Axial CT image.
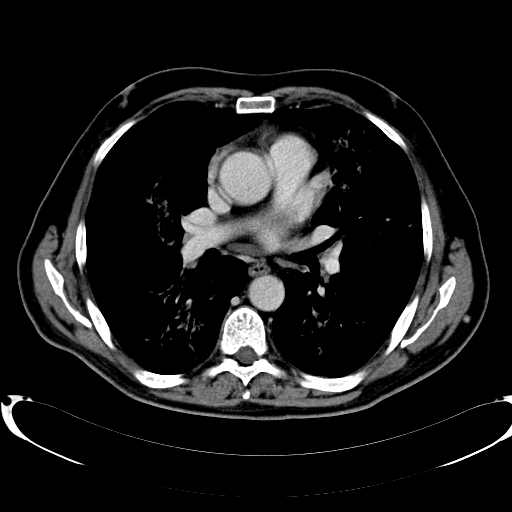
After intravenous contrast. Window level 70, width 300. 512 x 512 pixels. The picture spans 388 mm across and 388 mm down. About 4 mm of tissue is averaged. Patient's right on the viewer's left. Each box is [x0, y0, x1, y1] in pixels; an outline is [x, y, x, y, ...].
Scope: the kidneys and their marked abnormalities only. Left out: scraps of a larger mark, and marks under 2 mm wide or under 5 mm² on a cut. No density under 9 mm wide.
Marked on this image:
This slice is about 16 cm above the level of the kidneys and shows no kidney.